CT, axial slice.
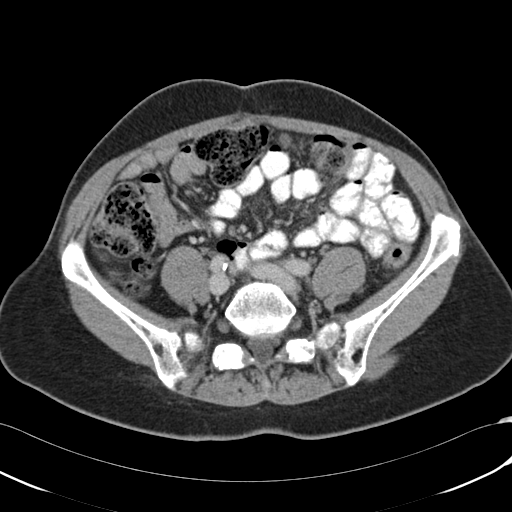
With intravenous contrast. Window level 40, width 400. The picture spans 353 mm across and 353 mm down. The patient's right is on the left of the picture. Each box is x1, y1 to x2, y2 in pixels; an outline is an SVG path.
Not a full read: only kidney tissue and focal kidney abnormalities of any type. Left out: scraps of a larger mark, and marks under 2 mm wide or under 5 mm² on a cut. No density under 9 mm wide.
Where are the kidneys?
No kidney is on this slice, which lies about 5 cm below the level of the kidneys.
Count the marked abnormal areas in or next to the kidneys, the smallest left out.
None.